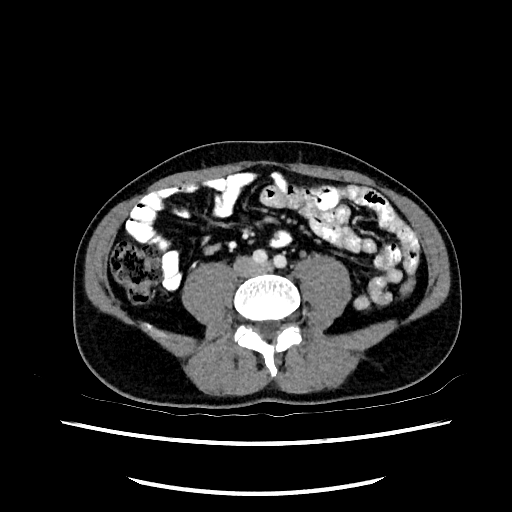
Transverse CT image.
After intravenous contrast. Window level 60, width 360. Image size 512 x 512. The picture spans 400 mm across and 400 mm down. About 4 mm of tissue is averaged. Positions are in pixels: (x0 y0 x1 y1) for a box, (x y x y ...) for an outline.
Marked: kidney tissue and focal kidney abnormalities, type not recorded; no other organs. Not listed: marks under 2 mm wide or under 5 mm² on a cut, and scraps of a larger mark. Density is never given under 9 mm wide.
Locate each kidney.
This slice is about 3 cm below the level of the kidneys and shows no kidney.
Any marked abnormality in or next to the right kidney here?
No.
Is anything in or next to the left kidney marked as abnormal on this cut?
No.